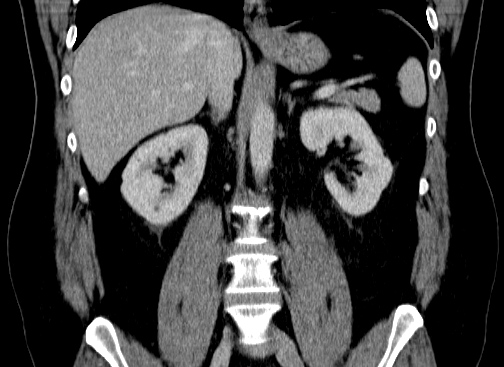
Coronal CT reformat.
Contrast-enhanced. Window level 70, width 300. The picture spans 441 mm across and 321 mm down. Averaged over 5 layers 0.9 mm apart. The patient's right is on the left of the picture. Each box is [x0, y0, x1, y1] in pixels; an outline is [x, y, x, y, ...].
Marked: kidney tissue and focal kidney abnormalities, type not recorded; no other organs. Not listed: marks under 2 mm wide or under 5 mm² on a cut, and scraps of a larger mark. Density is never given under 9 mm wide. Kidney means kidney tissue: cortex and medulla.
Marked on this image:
Right kidney tissue: [119, 123, 210, 227]. Left kidney tissue: [298, 106, 395, 218].
[{"finding": "focal abnormality", "kidney": "right", "notes": "under 5 mm on this cut", "location": "[153, 205, 161, 212]"}]
No focal abnormality is recorded in the left kidney on this cut.